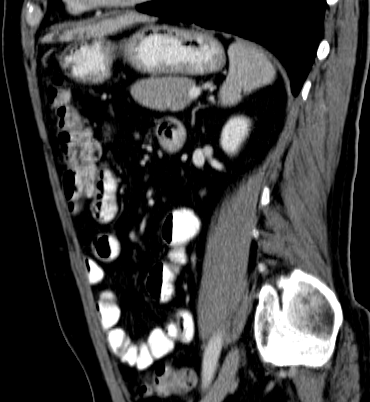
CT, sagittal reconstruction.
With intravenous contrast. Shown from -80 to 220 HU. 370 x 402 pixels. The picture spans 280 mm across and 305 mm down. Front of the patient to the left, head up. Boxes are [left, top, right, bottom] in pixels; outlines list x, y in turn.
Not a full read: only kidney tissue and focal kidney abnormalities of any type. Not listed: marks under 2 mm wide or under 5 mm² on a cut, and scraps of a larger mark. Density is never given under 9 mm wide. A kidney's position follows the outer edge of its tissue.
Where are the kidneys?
Left kidney tissue: outline [236, 116, 246, 117, 249, 120, 250, 132, 240, 148, 240, 150, 236, 154, 227, 154, 221, 146, 221, 133, 222, 129, 227, 121, 232, 117].
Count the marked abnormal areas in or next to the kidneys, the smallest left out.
None.
No abnormality is recorded in the left kidney on this cut.